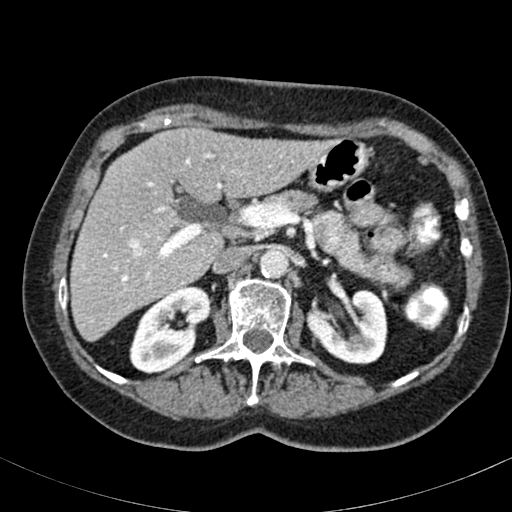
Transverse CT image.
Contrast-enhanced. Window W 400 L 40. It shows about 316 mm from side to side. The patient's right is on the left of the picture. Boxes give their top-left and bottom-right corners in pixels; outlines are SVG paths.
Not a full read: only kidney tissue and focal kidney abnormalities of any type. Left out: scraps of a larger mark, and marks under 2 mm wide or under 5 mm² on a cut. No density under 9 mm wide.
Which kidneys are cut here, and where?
Right kidney tissue: outline M190 287H194L195 290H201L202 292L206 293L207 299L209 300V316L206 319H202L201 321L191 322L188 319L187 313H181L180 311H178L172 319L168 318L165 320V321L169 324L170 331L185 332L193 329L194 345L191 349V352L188 355H186L185 358H182L177 365H174L172 368H168L165 371H158L157 373H144L143 371H139L138 369L134 368L133 362L131 361V347L133 346L134 335L138 330L139 322L144 317V314L149 309L153 308L157 303L169 297L172 293H176L180 290H185L186 288Z. Left kidney tissue: outline M361 290L374 293L381 300L382 305L384 306V312L386 313L387 334L386 343L384 344V352L379 357L378 360H375L371 363H352L340 360L336 356L332 355L319 342L318 338L316 337L313 330L309 327L308 324V316L311 311H322L323 313L327 314V320L334 327V330L343 339H351L353 335L358 333V330L356 329V322L359 321L361 318L360 310L353 305V295L356 292H360Z, cut through its middle third.
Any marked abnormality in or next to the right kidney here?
No. No lesion is recorded in the right kidney on this cut.
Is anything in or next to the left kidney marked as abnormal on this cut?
No. The left kidney shows no marked lesion here.